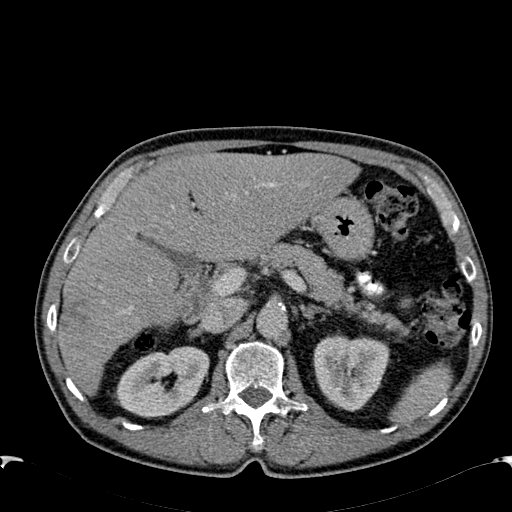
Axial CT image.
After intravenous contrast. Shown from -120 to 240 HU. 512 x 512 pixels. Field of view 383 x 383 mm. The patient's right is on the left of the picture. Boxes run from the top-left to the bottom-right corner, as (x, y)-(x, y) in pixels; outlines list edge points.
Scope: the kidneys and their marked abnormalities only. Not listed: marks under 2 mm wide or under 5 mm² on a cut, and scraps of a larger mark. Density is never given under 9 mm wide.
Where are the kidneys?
Right kidney tissue: (115, 345)-(211, 419), at the level of its interpolar region. The left renal parenchyma is at (312, 334)-(391, 413), cut through its upper pole.
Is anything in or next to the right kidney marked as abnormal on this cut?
No. No lesion is recorded in the right kidney on this cut.
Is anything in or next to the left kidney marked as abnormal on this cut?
No. No focal abnormality is marked in the left kidney on this image.